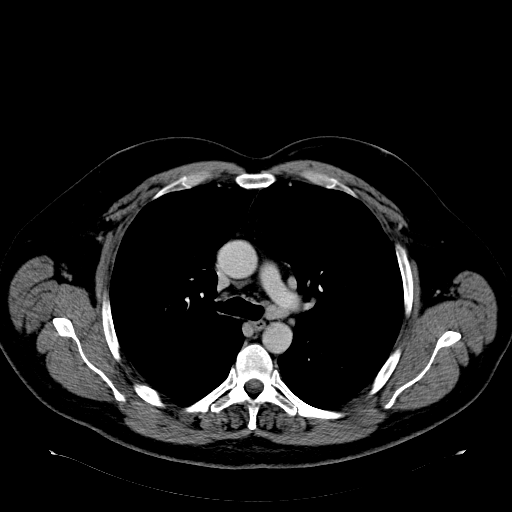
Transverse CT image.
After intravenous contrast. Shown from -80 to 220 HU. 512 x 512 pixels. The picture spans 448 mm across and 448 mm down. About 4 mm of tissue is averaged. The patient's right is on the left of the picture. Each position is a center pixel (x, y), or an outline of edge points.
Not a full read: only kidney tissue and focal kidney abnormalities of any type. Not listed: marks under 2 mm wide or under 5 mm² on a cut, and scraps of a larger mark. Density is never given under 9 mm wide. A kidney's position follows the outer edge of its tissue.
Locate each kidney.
This slice is about 18 cm above the level of the kidneys and shows no kidney.
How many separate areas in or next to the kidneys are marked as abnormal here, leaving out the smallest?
None.